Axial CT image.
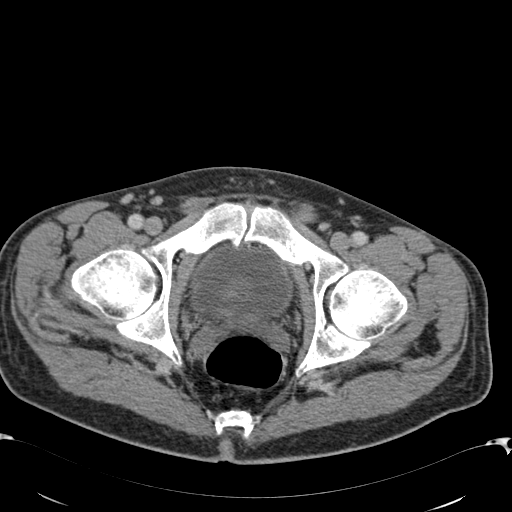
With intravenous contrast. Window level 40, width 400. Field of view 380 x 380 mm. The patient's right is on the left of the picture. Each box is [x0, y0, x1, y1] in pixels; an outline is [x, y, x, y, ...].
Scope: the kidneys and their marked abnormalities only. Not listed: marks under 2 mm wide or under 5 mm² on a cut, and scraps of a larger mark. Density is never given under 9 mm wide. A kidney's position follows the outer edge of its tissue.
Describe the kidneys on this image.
The slice lies below the level of the kidneys, by roughly 10 cm; no kidney tissue is cut.